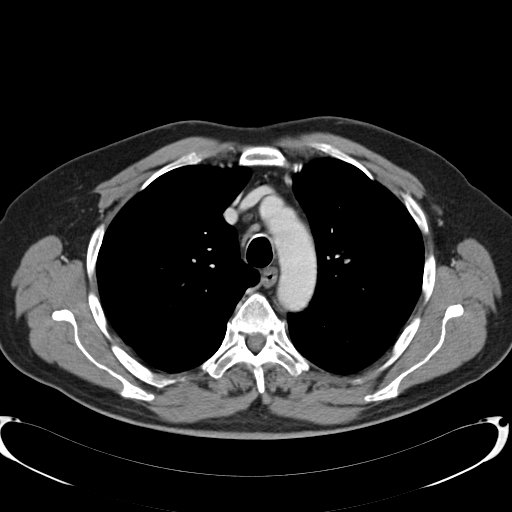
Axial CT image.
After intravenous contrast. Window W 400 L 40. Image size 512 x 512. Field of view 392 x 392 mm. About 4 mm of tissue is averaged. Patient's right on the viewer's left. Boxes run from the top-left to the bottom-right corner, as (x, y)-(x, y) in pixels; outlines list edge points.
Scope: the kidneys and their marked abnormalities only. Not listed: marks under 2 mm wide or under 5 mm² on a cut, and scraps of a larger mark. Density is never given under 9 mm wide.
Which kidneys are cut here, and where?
No kidney is on this slice, which lies roughly 20 cm above the level of the kidneys.
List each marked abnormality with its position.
None.